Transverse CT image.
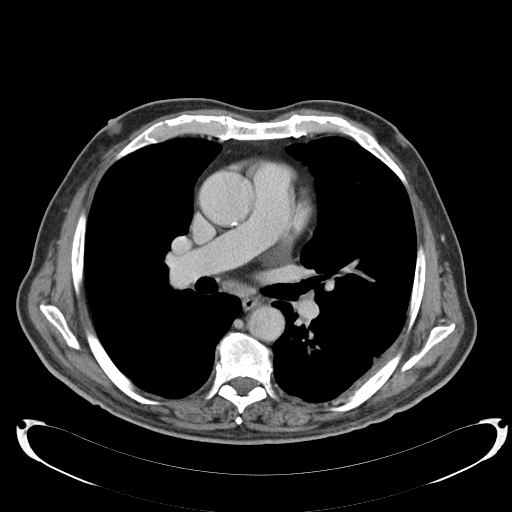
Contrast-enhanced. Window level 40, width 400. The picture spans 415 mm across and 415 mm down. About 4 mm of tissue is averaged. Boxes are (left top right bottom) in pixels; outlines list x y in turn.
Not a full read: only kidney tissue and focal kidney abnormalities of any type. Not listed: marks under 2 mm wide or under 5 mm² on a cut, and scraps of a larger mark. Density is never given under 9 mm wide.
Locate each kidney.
This slice is about 18 cm above the level of the kidneys and shows no kidney.
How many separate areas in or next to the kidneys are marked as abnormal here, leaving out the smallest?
None.